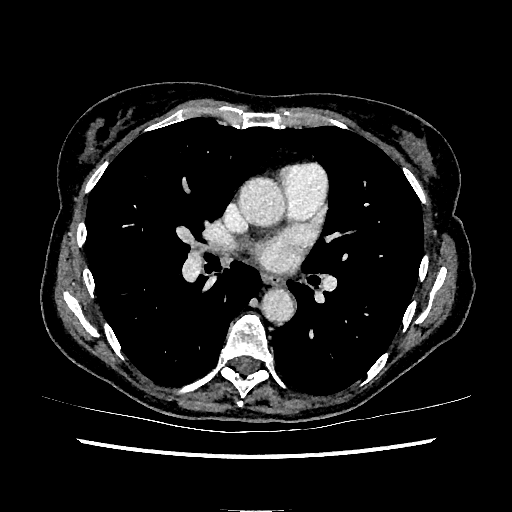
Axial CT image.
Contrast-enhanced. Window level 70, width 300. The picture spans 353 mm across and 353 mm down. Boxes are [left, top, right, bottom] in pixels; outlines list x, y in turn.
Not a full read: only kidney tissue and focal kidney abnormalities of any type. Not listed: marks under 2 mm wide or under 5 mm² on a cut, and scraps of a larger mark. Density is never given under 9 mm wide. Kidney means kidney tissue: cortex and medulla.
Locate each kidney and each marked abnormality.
No kidney is on this slice, which lies roughly 13 cm above the level of the kidneys.